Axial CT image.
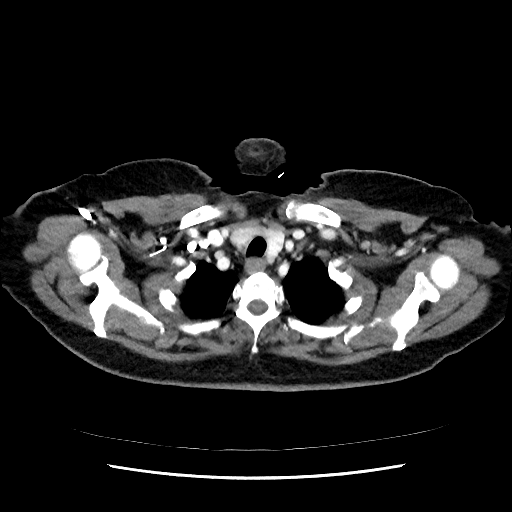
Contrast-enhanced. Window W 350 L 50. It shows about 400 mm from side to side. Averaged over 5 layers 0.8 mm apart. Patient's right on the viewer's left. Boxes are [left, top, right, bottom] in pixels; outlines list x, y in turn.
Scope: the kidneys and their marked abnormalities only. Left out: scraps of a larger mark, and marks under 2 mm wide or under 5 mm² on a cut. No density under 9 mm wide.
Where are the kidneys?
The slice lies above the level of the kidneys, by about 20 cm; no kidney tissue is cut.
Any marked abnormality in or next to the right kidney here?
No.
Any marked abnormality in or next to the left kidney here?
No.